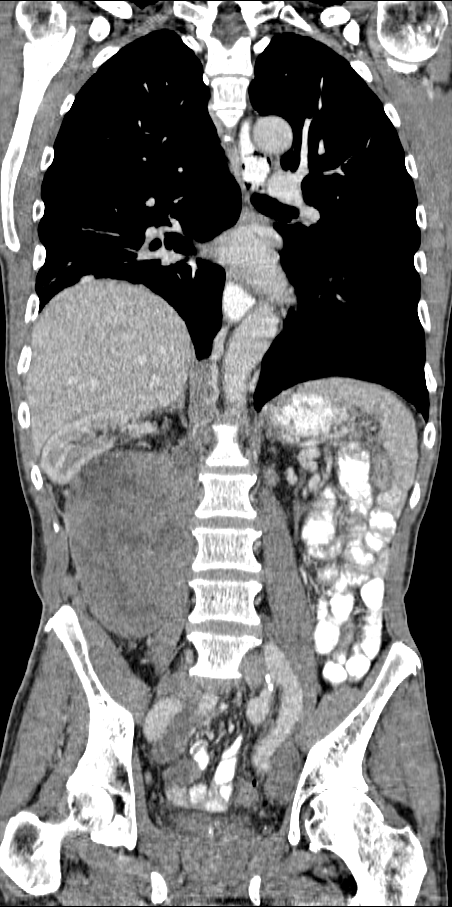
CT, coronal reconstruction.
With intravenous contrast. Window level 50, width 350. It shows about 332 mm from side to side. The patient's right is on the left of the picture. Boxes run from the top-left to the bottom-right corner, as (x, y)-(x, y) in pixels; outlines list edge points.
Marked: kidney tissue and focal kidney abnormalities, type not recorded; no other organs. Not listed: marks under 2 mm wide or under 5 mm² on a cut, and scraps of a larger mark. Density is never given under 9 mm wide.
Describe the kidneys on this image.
The right renal parenchyma is at (38, 409)-(130, 486). No left kidney on this image.
The right kidney shows no marked lesion here.